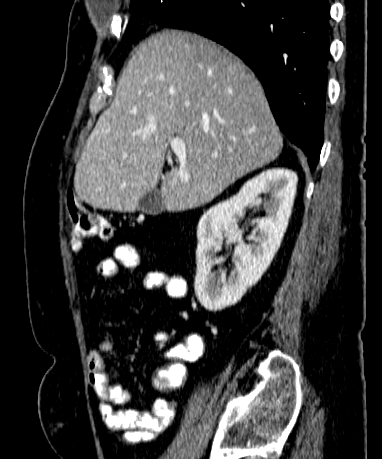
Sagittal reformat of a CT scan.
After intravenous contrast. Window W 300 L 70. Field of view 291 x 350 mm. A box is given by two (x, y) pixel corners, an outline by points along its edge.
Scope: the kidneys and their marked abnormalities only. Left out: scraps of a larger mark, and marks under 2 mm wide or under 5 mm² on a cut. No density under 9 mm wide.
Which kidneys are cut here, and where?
Right kidney (193, 165)-(300, 315).
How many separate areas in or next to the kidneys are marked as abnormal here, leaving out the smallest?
None.
The right kidney shows no marked focal lesion here.